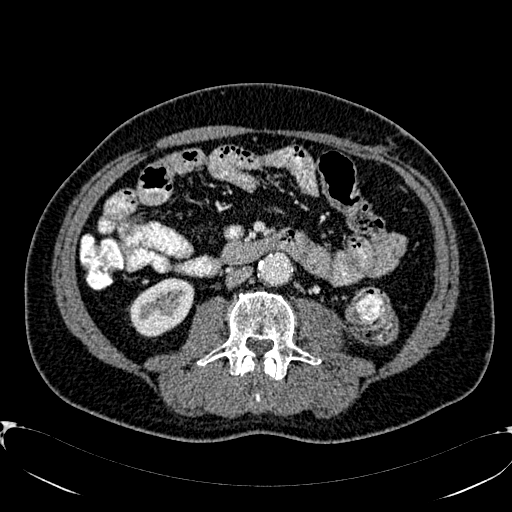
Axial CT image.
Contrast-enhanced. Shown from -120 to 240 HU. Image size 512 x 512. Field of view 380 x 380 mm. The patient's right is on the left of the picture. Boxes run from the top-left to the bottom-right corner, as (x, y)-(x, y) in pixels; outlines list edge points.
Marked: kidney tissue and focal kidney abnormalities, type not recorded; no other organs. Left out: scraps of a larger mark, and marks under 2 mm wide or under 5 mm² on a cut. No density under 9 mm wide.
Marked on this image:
Right kidney tissue: (129, 278)-(195, 337); the slice crosses its lower pole. The left kidney is not seen on this cut.
No focal lesion is recorded in the right kidney on this cut.